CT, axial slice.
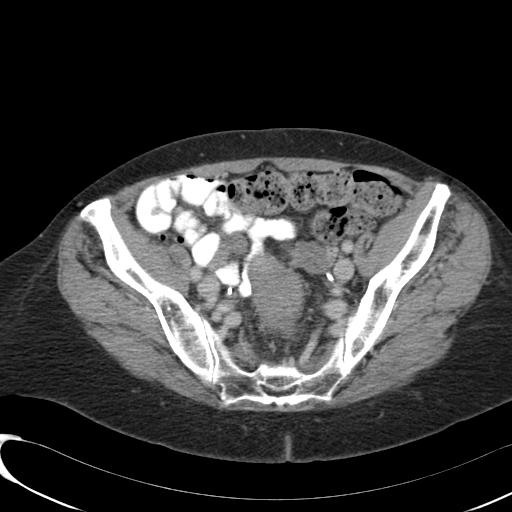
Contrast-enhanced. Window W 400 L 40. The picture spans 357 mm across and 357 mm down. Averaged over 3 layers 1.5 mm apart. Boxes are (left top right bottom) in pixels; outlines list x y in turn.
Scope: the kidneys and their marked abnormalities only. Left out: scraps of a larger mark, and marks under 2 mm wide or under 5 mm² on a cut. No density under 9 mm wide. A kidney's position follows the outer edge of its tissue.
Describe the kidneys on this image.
This slice is about 11 cm below the level of the kidneys and shows no kidney.